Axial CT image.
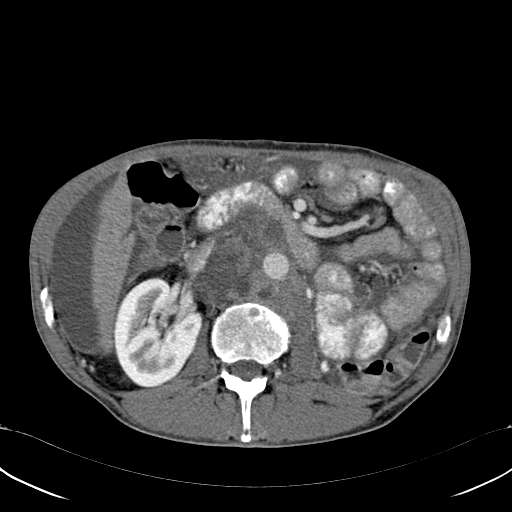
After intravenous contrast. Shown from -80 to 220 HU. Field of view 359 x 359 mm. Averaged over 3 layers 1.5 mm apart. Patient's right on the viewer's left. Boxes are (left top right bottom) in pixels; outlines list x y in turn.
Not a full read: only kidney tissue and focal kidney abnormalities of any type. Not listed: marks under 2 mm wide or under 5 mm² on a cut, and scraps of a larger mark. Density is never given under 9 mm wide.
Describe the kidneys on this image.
Right kidney tissue: (114 277 203 389), at the level of its middle third. There is no left kidney.
No focal abnormality is marked in the right kidney on this image.